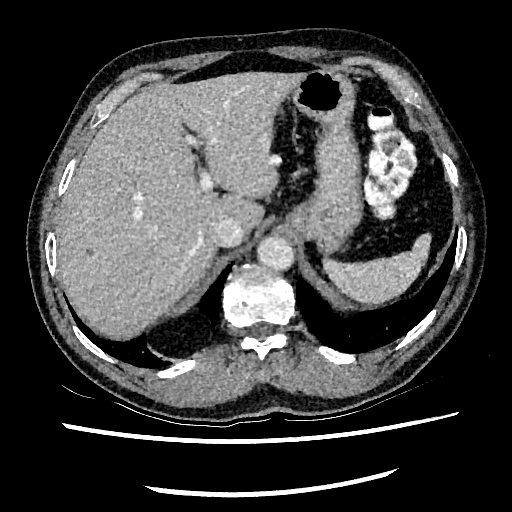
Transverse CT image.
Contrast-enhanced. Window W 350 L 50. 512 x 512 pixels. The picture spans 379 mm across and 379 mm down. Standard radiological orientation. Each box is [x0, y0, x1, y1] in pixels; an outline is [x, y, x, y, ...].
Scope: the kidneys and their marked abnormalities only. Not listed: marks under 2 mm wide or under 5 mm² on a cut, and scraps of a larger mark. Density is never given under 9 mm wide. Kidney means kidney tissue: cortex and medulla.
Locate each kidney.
This slice is roughly 3 cm above the level of the kidneys and shows no kidney.
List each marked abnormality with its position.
None.